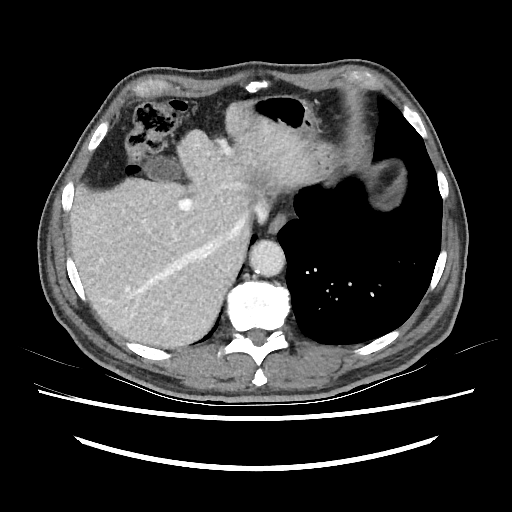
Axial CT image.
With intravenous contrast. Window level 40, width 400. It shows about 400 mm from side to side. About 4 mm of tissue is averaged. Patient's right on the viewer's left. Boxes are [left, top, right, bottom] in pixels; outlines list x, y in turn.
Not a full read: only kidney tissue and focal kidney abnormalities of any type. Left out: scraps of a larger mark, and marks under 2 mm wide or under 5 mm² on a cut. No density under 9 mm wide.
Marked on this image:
The slice lies above the level of the kidneys, by about 3 cm; no kidney tissue is cut.